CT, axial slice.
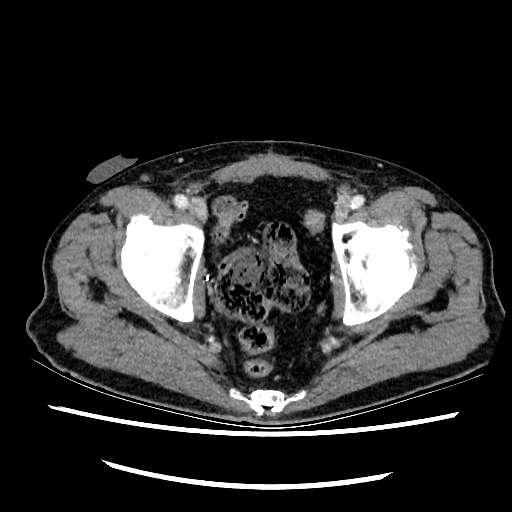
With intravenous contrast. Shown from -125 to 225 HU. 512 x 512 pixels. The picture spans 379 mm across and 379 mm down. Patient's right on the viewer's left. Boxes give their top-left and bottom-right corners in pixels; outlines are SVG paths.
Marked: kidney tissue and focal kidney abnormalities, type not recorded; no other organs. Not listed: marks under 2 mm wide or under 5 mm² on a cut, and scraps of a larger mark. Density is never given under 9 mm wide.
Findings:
The slice lies below the level of the kidneys, by about 16 cm; no kidney tissue is cut.